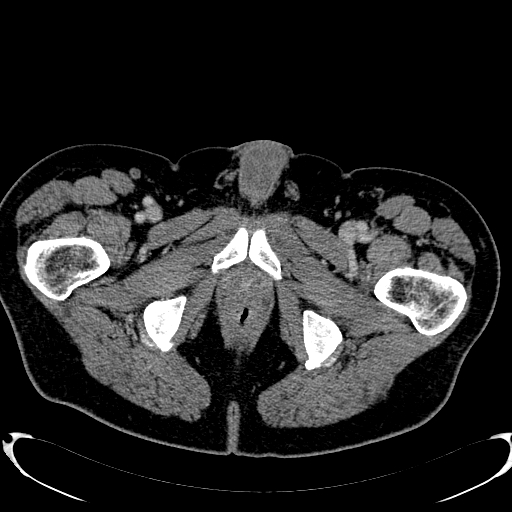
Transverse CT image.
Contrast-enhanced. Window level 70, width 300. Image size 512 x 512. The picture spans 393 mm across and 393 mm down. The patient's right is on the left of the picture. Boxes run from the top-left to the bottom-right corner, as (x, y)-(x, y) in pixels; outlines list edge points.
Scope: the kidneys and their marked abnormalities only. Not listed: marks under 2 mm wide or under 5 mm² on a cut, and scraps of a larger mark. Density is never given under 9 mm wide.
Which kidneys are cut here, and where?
No kidney is on this slice, which lies roughly 21 cm below the level of the kidneys.
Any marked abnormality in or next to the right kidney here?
No.
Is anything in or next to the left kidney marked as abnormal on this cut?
No.